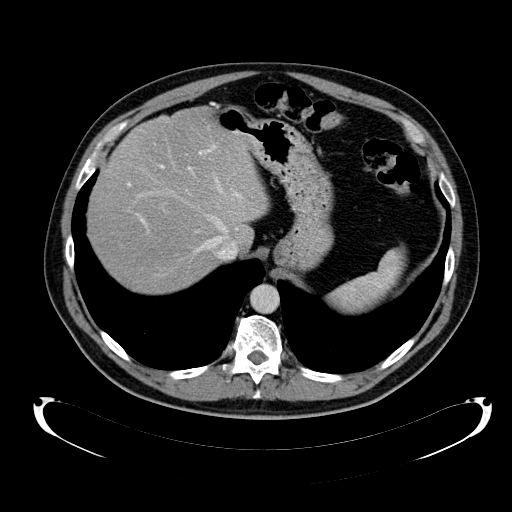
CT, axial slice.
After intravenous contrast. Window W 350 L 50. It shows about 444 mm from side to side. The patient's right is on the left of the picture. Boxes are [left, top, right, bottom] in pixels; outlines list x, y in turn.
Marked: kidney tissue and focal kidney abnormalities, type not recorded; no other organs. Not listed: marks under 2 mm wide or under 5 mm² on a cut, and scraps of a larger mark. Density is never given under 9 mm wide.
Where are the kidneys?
The slice lies above the level of the kidneys, by about 5 cm; no kidney tissue is cut.
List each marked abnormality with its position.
None.